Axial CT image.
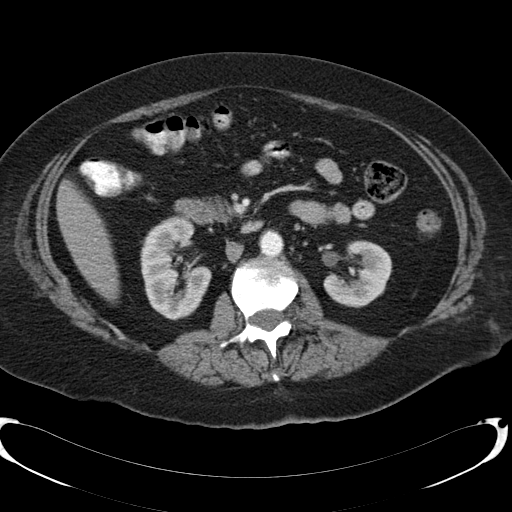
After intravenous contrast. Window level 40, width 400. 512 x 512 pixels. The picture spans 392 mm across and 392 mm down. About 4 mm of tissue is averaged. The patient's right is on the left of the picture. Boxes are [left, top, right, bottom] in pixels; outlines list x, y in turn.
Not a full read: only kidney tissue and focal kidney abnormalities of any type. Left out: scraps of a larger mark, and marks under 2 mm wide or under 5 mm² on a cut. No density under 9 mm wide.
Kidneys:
The right renal parenchyma is at [139, 216, 213, 322]. The left renal parenchyma is at [322, 238, 393, 309], at the level of its mid portion.
No abnormality is recorded in either kidney on this cut.